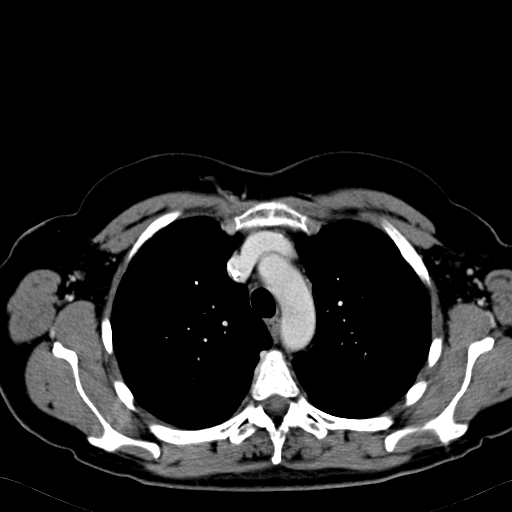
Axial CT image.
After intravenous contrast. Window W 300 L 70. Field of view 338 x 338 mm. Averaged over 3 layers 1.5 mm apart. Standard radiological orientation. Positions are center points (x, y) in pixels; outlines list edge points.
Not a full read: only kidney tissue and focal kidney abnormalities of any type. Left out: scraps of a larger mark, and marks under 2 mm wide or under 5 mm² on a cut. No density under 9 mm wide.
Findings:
The slice lies above the level of the kidneys, by about 17 cm; no kidney tissue is cut.